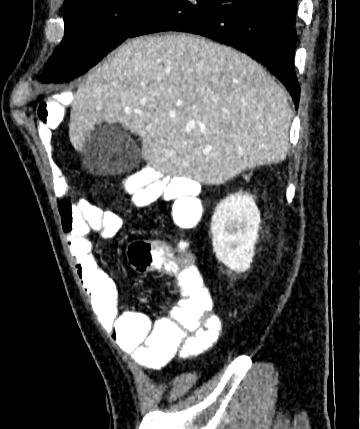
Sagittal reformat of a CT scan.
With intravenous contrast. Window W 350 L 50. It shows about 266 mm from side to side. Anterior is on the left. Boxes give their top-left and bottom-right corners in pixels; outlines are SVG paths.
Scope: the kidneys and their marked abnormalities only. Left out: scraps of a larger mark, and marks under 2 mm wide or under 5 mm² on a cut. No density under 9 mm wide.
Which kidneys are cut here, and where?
Right kidney tissue: x1=209 y1=192 x2=263 y2=273.
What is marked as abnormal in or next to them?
No focal abnormality is marked in the right kidney on this image.